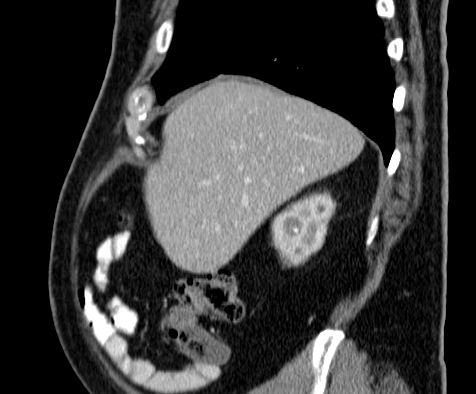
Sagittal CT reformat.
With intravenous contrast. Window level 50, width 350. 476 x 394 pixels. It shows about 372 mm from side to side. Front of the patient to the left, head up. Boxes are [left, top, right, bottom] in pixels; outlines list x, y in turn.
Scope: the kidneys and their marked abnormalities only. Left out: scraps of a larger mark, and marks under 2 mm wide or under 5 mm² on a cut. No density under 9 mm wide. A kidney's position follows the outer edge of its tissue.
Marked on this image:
Right kidney tissue: outline [320, 194, 328, 196, 335, 204, 334, 210, 326, 224, 325, 234, 321, 245, 311, 256, 299, 263, 283, 263, 282, 257, 276, 248, 272, 238, 273, 223, 275, 218, 283, 211, 291, 211, 293, 209, 293, 204, 297, 201, 303, 198].
Abnormality of the right kidney, anterior part, 7 x 6 mm, at [283, 204, 294, 214].
5 x 4 mm abnormality of the right kidney, lower pole, at [294, 246, 302, 255].
The right kidney has an abnormality of 6 x 5 mm, posterior part, at [316, 205, 326, 212].